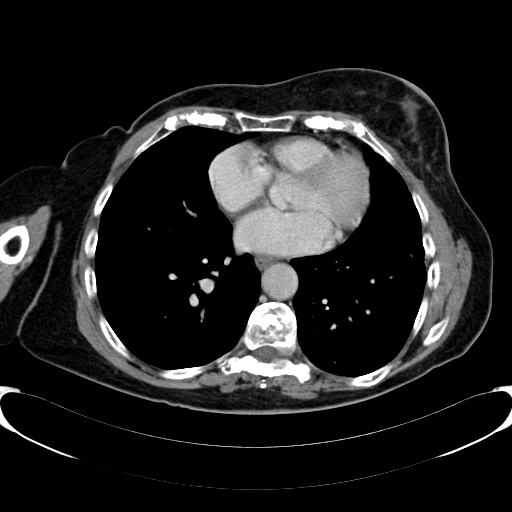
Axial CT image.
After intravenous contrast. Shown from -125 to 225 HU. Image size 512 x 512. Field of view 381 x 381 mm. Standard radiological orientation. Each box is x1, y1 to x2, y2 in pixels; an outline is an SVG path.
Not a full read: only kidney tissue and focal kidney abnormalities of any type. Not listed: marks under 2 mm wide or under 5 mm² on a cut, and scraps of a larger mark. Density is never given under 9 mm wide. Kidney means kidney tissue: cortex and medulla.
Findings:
The slice lies above the level of the kidneys, by about 6 cm; no kidney tissue is cut.